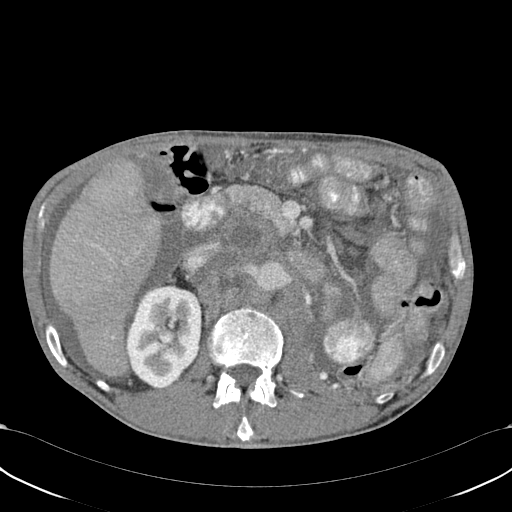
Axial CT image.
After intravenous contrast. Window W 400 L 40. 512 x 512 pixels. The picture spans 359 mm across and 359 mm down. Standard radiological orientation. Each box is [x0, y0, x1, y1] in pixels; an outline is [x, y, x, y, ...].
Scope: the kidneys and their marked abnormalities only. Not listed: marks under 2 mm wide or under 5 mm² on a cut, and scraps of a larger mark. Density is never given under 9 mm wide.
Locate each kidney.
The right renal parenchyma is at [125, 286, 203, 390]. The left renal fossa holds no kidney.
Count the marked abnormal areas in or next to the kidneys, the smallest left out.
None.
The right kidney shows no marked abnormality here.